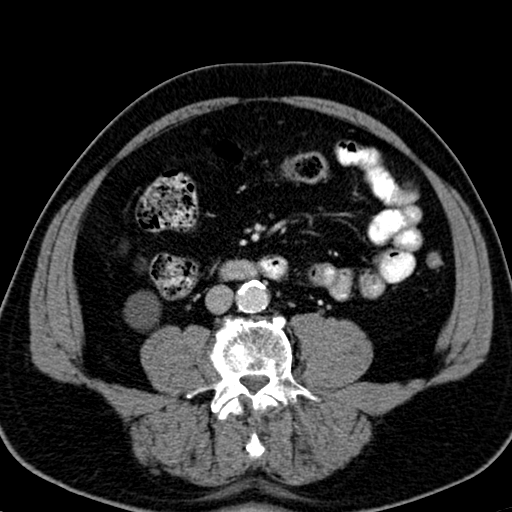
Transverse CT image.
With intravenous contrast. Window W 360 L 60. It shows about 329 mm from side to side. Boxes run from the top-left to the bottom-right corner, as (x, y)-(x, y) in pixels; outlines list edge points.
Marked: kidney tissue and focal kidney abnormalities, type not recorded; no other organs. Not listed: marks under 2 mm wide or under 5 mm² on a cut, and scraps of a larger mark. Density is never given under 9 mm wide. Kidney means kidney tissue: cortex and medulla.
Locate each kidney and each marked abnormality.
No right kidney tissue is outlined on this cut, only the focal abnormality. The left kidney is not seen on this cut.
Focal abnormality of the right kidney, 25 mm, at (124, 292)-(161, 331); mean about 10 HU, close to water in density.